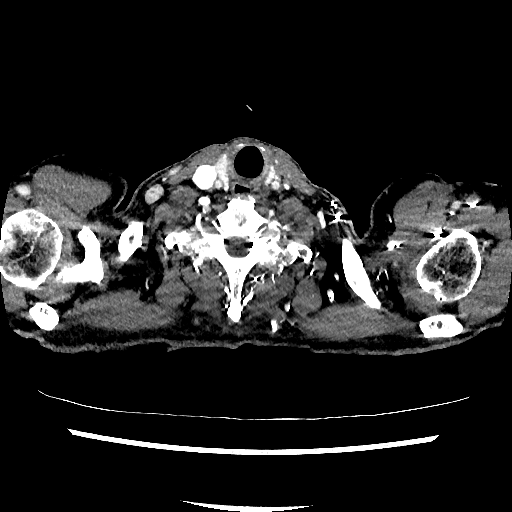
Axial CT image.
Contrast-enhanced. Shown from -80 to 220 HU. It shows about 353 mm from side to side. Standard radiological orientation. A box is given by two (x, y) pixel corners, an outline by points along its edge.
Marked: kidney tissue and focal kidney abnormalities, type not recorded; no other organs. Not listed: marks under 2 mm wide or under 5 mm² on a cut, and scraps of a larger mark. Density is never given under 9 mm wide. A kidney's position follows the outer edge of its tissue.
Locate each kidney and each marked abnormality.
No kidney is on this slice, which lies roughly 25 cm above the level of the kidneys.